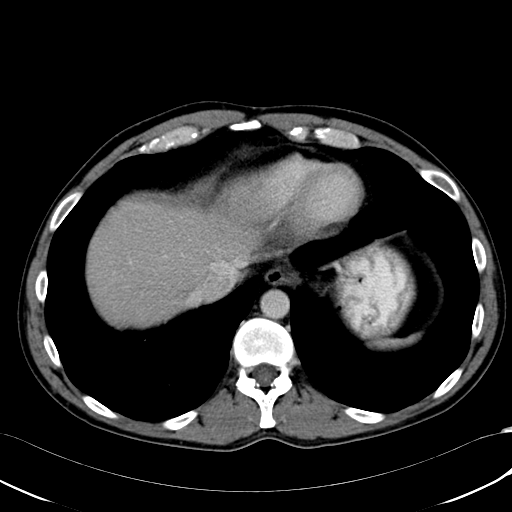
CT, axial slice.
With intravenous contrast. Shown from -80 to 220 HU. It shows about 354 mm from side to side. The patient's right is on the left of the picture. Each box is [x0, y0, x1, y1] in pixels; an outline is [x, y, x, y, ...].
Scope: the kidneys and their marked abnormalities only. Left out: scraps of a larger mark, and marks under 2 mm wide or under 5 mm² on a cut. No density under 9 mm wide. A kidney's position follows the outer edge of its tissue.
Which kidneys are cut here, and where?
The slice lies above the level of the kidneys, by roughly 5 cm; no kidney tissue is cut.
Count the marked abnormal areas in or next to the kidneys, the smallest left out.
None.